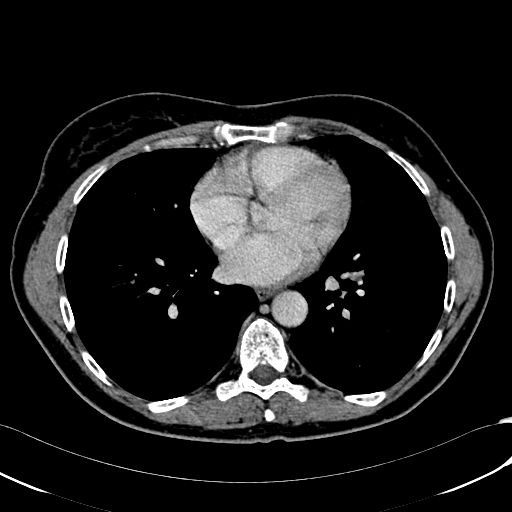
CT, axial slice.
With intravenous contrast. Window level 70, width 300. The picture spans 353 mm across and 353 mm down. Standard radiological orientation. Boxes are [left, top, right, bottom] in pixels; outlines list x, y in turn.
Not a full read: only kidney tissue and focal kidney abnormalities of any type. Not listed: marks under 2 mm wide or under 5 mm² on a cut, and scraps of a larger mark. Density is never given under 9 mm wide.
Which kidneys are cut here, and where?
This slice is about 10 cm above the level of the kidneys and shows no kidney.
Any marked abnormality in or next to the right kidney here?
No.
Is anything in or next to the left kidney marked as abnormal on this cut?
No.